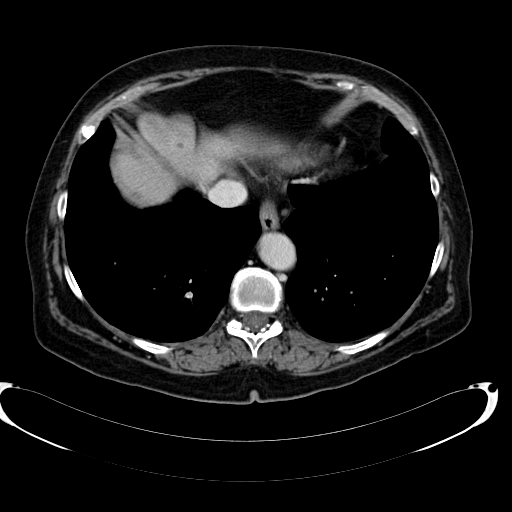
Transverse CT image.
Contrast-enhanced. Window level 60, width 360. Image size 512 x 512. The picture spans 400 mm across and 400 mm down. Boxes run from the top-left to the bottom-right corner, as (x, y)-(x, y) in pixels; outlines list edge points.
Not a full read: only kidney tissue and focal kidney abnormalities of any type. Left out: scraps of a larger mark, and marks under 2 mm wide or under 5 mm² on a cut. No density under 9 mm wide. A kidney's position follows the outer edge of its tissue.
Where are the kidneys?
The slice lies above the level of the kidneys, by about 6 cm; no kidney tissue is cut.
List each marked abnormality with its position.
None.